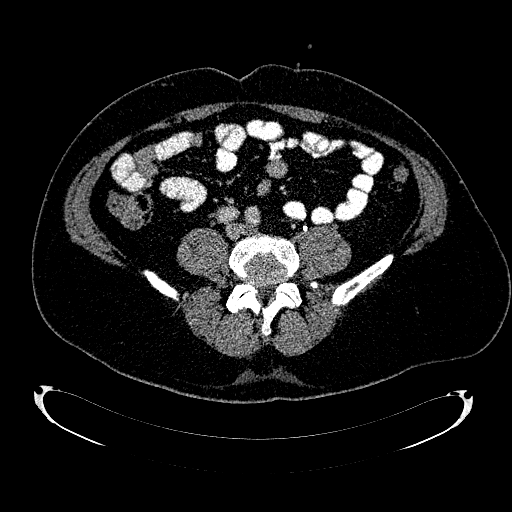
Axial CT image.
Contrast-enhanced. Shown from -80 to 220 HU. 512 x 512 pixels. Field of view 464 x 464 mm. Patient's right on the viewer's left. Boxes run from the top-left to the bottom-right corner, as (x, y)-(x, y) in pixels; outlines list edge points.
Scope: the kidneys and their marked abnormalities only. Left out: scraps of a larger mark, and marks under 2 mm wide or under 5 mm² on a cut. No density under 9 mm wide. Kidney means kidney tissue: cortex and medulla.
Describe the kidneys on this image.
The slice lies below the level of the kidneys, by about 4 cm; no kidney tissue is cut.